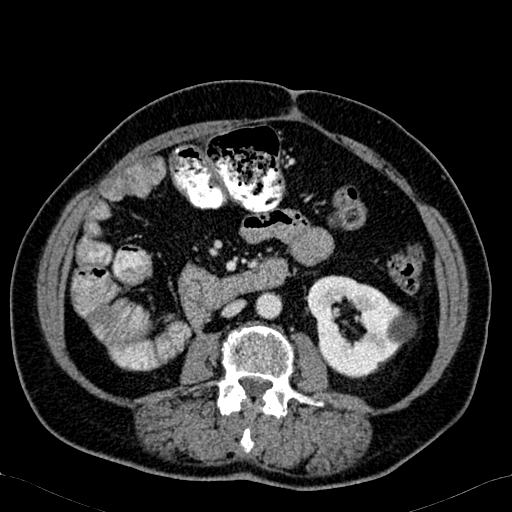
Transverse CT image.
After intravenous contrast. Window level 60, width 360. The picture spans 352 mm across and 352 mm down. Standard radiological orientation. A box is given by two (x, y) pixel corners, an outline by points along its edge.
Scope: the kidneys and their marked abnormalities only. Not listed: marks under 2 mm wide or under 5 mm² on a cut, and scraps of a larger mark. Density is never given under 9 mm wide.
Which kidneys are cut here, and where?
The right kidney is absent. Left kidney tissue: outline (329, 276) (348, 277) (358, 283) (370, 286) (379, 291) (403, 312) (393, 320) (388, 329) (387, 336) (391, 340) (400, 344) (400, 347) (390, 358) (380, 364) (374, 371) (369, 374) (354, 376) (343, 374) (337, 371) (327, 361) (320, 349) (316, 317) (308, 305) (308, 294) (316, 283).
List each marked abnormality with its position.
- Lesion of the left kidney, lateral part, 2.2 x 2.0 cm, outline (402, 313) (407, 313) (415, 321) (417, 326) (417, 333) (413, 338) (404, 342) (402, 345) (390, 340) (387, 337) (388, 335) (388, 328) (393, 319) (399, 314); attenuation near 5 HU, darker than the nearby kidney tissue (about 170 HU).